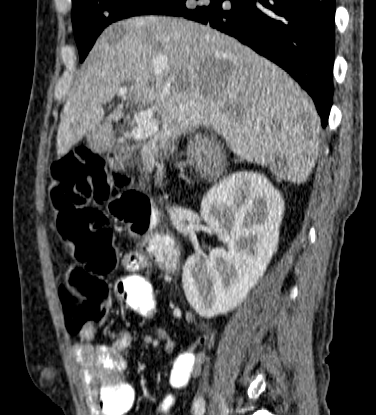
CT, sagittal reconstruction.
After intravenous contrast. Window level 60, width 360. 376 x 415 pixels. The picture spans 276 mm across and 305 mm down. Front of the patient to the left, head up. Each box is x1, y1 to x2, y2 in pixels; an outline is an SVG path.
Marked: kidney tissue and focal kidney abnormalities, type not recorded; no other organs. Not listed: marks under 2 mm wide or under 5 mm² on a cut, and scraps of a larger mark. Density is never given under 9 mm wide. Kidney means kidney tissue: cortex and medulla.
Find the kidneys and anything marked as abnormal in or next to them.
Right kidney tissue: outline M236 172H255L269 180L275 188L278 195L283 201L281 207V209L283 211L280 216V226L277 232L278 238L276 240V245L273 249L274 251L266 264L262 276L251 287V290L246 294L242 302L237 304L231 310H227L214 317H204L196 312L195 308L188 302L183 286V268L187 260L195 253H205L207 255L216 247H221L226 251L228 250L229 246L223 241L220 236V232L214 229L204 220L202 214V204L206 194L211 188L218 186Z.
The right kidney shows no marked abnormality here.